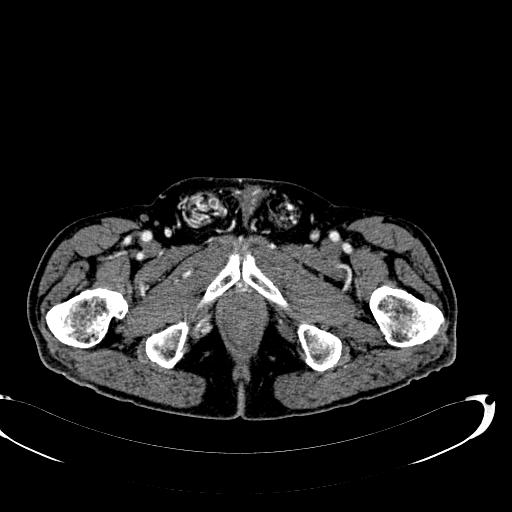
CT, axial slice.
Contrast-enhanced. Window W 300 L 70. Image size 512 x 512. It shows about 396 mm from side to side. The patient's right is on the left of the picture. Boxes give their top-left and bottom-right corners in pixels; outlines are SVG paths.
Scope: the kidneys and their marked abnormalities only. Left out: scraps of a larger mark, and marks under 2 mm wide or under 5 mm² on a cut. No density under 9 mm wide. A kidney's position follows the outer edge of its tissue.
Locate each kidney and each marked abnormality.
This slice is roughly 21 cm below the level of the kidney and shows no kidney.